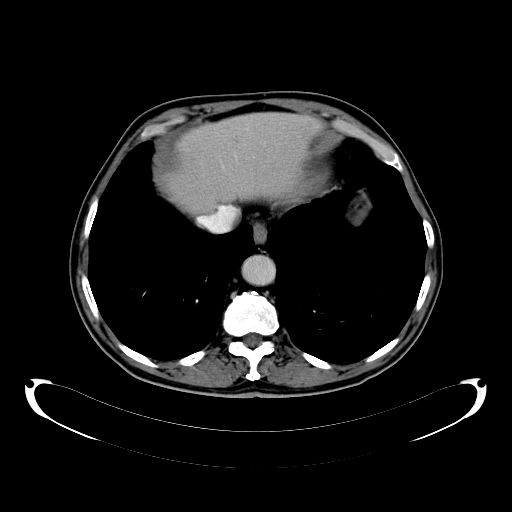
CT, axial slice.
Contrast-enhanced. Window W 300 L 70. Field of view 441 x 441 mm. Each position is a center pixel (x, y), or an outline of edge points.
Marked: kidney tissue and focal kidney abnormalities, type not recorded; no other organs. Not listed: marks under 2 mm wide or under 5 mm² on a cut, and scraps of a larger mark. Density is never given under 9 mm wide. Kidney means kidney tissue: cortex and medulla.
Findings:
This slice is about 3 cm above the level of the kidneys and shows no kidney.